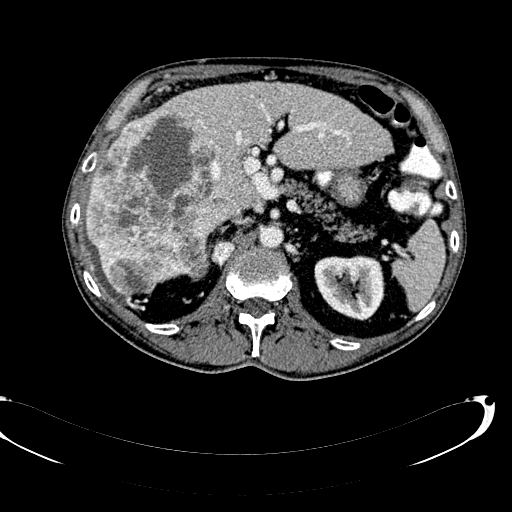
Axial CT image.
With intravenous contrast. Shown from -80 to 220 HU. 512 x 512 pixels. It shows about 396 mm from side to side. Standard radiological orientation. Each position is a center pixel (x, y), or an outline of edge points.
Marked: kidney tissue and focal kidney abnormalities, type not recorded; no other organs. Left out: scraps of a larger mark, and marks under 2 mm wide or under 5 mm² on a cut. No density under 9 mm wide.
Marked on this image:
There is no right kidney. Left kidney tissue: outline (357, 256) (370, 257) (371, 259) (378, 261) (381, 266) (381, 271) (383, 272) (383, 300) (381, 301) (379, 308) (376, 310) (376, 312) (366, 320) (348, 317) (347, 315) (337, 312) (330, 305) (328, 305) (325, 298) (319, 291) (317, 280) (315, 279) (315, 265) (319, 260) (325, 259) (326, 257) (341, 257) (342, 259) (351, 259) (352, 257), at the level of its upper third.
No focal abnormality is recorded in the left kidney on this cut.